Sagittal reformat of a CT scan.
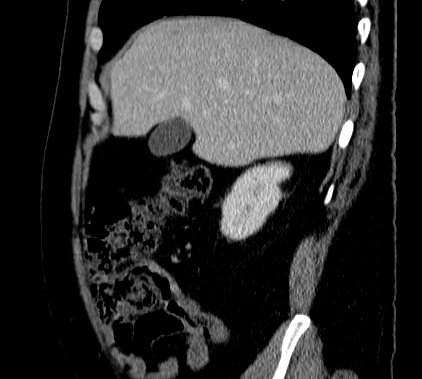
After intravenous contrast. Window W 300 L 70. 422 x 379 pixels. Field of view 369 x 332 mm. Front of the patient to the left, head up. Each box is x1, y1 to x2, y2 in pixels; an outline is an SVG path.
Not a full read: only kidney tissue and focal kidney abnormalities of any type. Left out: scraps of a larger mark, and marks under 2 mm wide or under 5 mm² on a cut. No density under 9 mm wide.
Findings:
Right kidney tissue: outline M270 163H284L291 168L290 178L282 182L279 187V189L283 193L278 200L277 204L266 215L261 226L253 233L247 235L244 238L235 240L227 238L224 235L221 228L222 209L225 198L231 191L238 177L254 167H261Z.
The right kidney shows no marked focal lesion here.